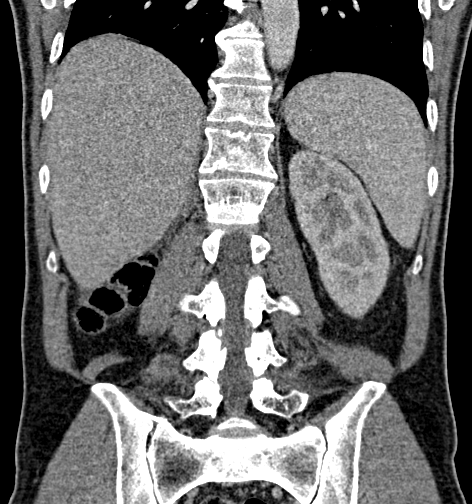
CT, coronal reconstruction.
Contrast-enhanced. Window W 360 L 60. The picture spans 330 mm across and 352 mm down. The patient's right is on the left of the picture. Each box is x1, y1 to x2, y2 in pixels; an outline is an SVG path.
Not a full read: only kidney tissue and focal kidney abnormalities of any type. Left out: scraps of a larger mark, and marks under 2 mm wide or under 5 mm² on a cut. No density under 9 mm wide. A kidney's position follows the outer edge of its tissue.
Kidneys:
The right kidney is not seen on this cut. Left kidney x1=287 y1=148 x2=392 y2=319.
No lesion is recorded in the left kidney on this cut.